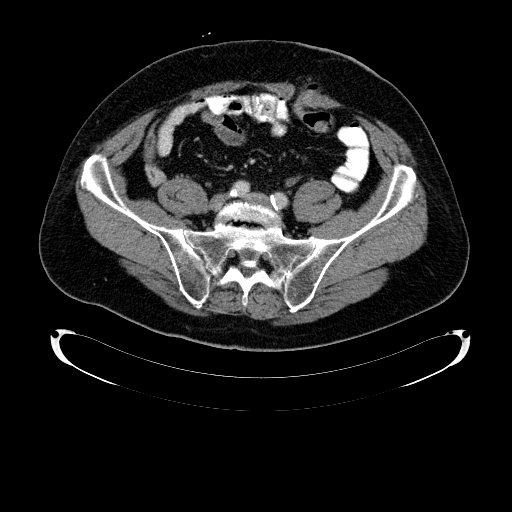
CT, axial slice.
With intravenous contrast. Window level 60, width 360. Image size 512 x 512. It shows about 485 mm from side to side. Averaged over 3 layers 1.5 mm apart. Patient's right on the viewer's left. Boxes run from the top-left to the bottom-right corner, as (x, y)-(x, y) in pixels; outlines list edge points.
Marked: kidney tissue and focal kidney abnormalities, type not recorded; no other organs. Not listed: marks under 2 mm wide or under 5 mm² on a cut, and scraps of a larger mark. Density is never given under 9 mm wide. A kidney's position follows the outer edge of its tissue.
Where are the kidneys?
No kidney is on this slice, which lies roughly 6 cm below the level of the kidneys.
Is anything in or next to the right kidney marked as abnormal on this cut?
No.
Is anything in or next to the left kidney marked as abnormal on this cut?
No.